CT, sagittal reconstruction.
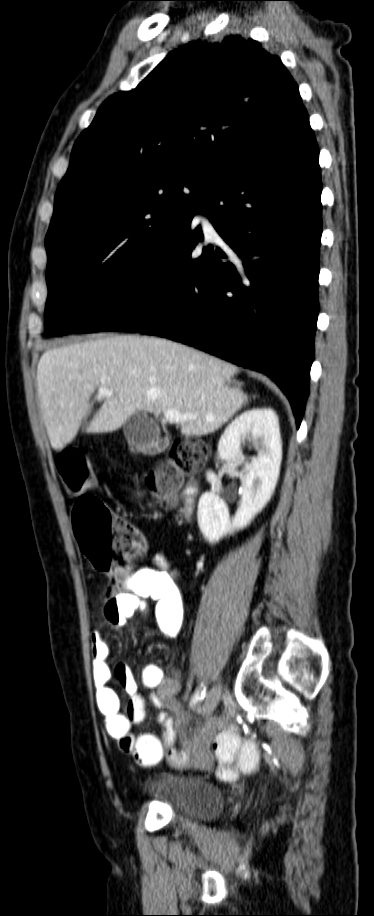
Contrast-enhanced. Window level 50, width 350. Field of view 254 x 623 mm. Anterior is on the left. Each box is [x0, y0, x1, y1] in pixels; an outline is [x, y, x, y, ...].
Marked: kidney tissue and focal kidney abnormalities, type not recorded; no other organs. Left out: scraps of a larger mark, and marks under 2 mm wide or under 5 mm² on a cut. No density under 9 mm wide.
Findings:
Right kidney tissue: outline [257, 406, 270, 407, 275, 411, 279, 420, 280, 439, 282, 447, 282, 461, 279, 468, 279, 478, 269, 501, 253, 517, 250, 525, 236, 532, 229, 532, 216, 542, 211, 543, 205, 538, 200, 530, 198, 521, 198, 506, 202, 494, 204, 492, 212, 492, 219, 497, 222, 497, 228, 506, 230, 516, 232, 518, 237, 513, 241, 502, 244, 472, 246, 466, 252, 456, 257, 453, 253, 443, 251, 441, 246, 441, 241, 446, 240, 455, 237, 459, 231, 462, 219, 461, 217, 459, 219, 440, 225, 429, 234, 419, 241, 415, 242, 413].
No focal abnormality is recorded in the right kidney on this cut.